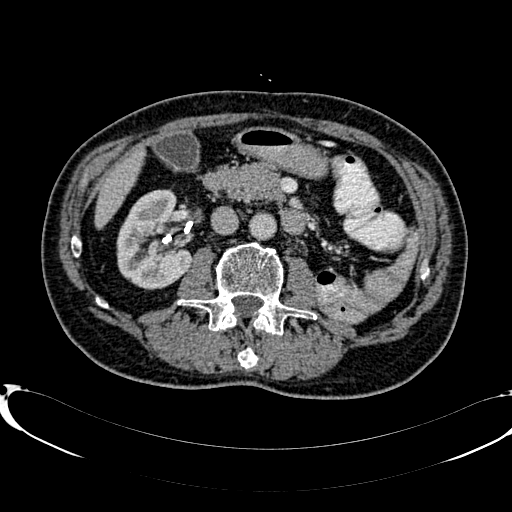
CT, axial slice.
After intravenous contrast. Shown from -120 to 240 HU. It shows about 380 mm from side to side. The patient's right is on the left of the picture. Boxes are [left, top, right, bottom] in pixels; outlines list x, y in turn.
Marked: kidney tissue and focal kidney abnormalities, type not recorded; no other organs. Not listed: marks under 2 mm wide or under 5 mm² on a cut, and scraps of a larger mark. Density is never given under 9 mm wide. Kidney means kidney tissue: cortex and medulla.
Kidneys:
Right kidney tissue: outline [156, 190, 170, 190, 172, 193, 174, 193, 175, 197, 177, 198, 177, 202, 175, 203, 174, 210, 168, 215, 168, 217, 161, 220, 152, 230, 150, 236, 144, 239, 143, 243, 140, 245, 140, 251, 138, 251, 135, 255, 134, 260, 141, 261, 146, 256, 147, 253, 150, 256, 154, 256, 157, 260, 159, 260, 172, 251, 186, 251, 190, 253, 191, 263, 189, 269, 185, 274, 180, 276, 175, 282, 169, 284, 166, 287, 153, 288, 152, 290, 150, 288, 143, 288, 137, 286, 130, 279, 125, 278, 121, 274, 117, 262, 117, 238, 121, 226, 127, 219, 128, 214, 131, 211, 133, 205, 144, 195]; the slice crosses its interpolar region. There is no left kidney.
| Finding | Site and notes | Size | Density | Location |
|---|---|---|---|---|
| focal lesion, right kidney | posterolateral part | 11 by 7 mm | - | [133, 249, 147, 262] |